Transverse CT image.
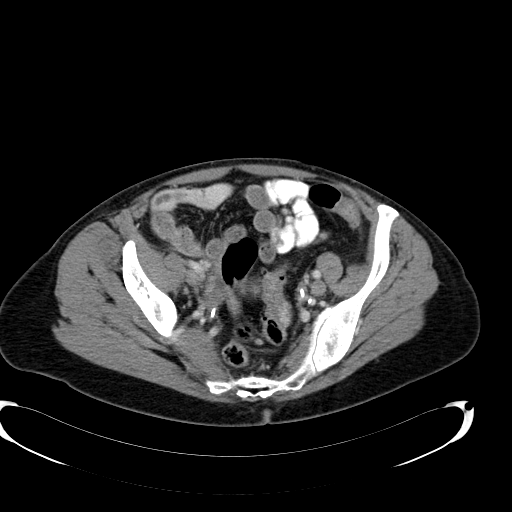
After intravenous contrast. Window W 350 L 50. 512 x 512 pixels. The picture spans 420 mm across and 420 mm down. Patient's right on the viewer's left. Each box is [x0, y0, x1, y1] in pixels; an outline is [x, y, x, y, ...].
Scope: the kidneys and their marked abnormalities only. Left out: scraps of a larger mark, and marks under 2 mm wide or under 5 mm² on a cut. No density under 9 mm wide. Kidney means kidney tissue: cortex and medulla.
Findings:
The slice lies below the level of the kidneys, by about 12 cm; no kidney tissue is cut.